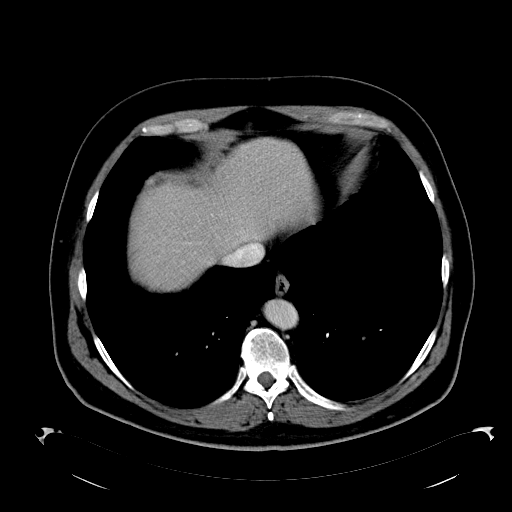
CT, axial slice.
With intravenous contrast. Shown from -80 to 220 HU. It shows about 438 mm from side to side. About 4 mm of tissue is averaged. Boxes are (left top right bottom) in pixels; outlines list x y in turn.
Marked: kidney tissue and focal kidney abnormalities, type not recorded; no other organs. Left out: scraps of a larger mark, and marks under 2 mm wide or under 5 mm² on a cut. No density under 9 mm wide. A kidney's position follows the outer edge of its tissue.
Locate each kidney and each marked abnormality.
No kidney is on this slice, which lies about 7 cm above the level of the kidneys.